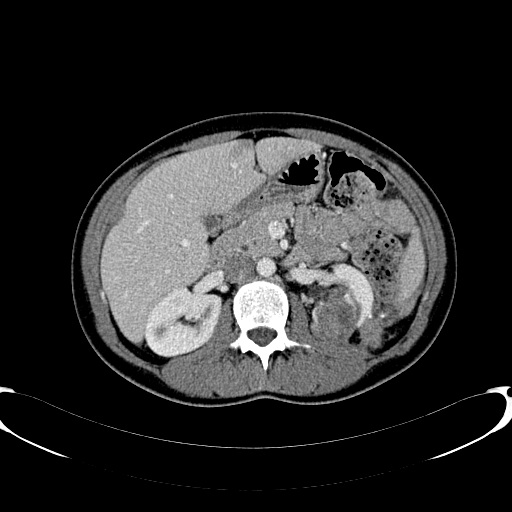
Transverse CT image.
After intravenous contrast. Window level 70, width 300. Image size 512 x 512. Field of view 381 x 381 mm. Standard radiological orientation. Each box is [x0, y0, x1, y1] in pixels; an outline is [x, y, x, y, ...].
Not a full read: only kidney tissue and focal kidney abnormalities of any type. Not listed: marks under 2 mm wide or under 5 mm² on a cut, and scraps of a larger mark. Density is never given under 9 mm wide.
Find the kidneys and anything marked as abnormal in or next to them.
The right renal parenchyma is at [144, 288, 223, 358]. Left kidney tissue: outline [338, 265, 349, 266, 358, 271, 365, 278, 366, 281, 368, 283, 369, 282, 369, 286, 372, 290, 371, 310, 358, 327, 355, 326, 356, 317, 352, 307, 341, 297, 333, 297, 337, 285, 334, 267].
The left kidney has an abnormality of 6.2 x 3.9 cm, outline [335, 296, 342, 297, 352, 306, 356, 316, 355, 325, 357, 327, 363, 326, 368, 318, 371, 317, 382, 317, 386, 319, 389, 323, 394, 323, 384, 329, 383, 339, 379, 347, 370, 347, 368, 345, 364, 345, 359, 338, 359, 331, 355, 331, 348, 338, 346, 344, 327, 343, 323, 341, 318, 341, 313, 337, 310, 329, 310, 323, 318, 322, 318, 318, 315, 314, 317, 308, 330, 298]; average density 55 HU, darker than the nearby kidney tissue (about 100 HU).
No focal abnormality is marked in the right kidney on this image.